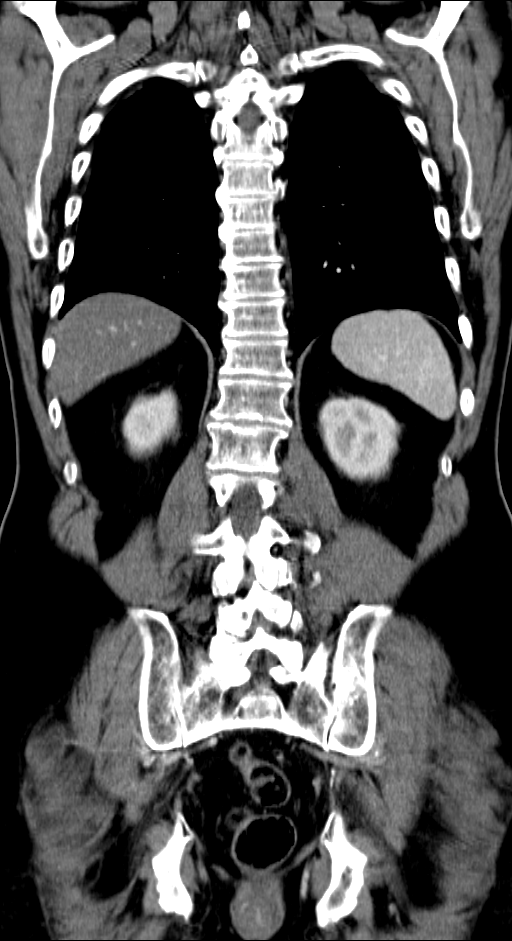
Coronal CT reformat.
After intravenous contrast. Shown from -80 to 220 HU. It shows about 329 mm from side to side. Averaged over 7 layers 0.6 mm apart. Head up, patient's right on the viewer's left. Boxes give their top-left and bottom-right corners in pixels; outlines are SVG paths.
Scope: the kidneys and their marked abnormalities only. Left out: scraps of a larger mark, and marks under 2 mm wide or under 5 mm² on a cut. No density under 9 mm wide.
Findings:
The right renal parenchyma is at x1=120 y1=393 x2=179 y2=456. The left renal parenchyma is at x1=321 y1=395 x2=399 y2=480.
No focal abnormality is marked in either kidney on this image.